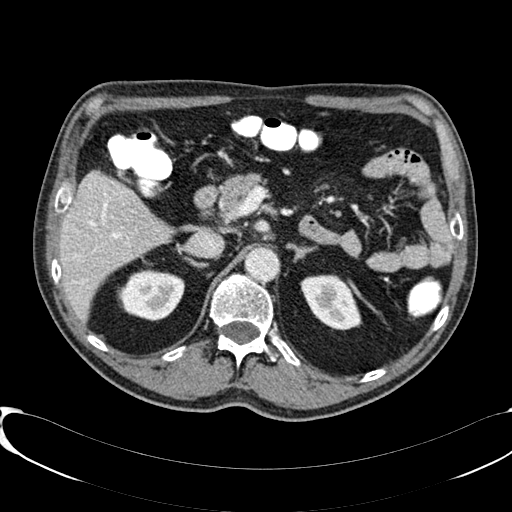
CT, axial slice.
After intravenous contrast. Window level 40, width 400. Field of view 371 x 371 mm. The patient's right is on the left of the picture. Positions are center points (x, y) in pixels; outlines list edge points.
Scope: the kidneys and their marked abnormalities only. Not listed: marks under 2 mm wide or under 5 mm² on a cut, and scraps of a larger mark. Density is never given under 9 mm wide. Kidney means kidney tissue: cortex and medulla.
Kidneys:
Right kidney tissue: outline (142, 272) (157, 273) (158, 275) (175, 276) (182, 280) (182, 282) (184, 283) (184, 294) (182, 295) (178, 305) (175, 307) (173, 312) (169, 313) (167, 316) (161, 317) (158, 320) (148, 320) (144, 317) (134, 315) (133, 313) (126, 311) (126, 309) (124, 308) (123, 300) (121, 299) (121, 291) (130, 281) (131, 277), at the level of its upper pole. Left kidney tissue: outline (315, 276) (335, 276) (342, 280) (349, 287) (349, 289) (351, 290) (353, 300) (355, 301) (357, 311) (359, 312) (360, 316) (360, 322) (357, 326) (346, 330) (330, 327) (323, 323) (312, 312) (311, 307) (306, 301) (304, 292) (302, 291) (302, 282) (308, 277), cut through its upper pole.
No focal abnormality is marked in either kidney on this image.